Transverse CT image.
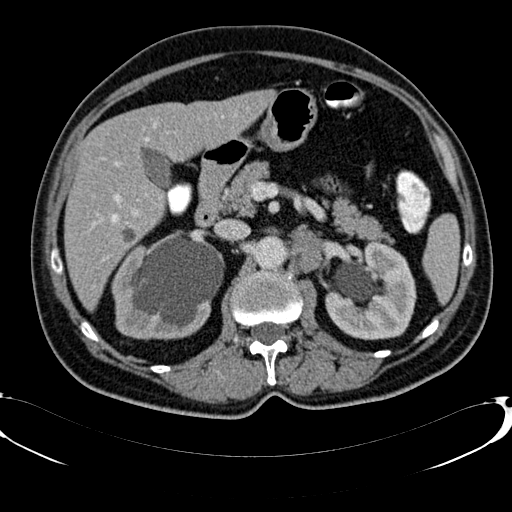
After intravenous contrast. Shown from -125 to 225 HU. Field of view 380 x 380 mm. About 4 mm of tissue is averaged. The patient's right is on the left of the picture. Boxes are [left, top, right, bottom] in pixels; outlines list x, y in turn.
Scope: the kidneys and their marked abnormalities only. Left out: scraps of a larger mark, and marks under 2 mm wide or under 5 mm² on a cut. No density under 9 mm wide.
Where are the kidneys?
Right kidney tissue: outline [138, 246, 145, 247, 149, 254, 145, 258, 142, 267, 133, 281, 130, 300, 139, 309, 146, 311, 149, 314, 159, 314, 166, 323, 176, 324, 180, 327, 188, 323, 194, 317, 198, 308, 203, 303, 208, 303, 210, 305, 210, 312, 205, 322, 192, 336, 183, 339, 136, 339, 123, 334, 117, 327, 115, 301, 112, 294, 112, 286, 116, 278, 118, 269, 120, 268, 126, 257, 132, 250], cut through its interpolar region. Left kidney tissue: outline [371, 243, 388, 245, 389, 247, 395, 249, 398, 253, 400, 253, 406, 259, 412, 277, 414, 278, 416, 290, 414, 314, 412, 315, 410, 325, 408, 326, 406, 331, 399, 337, 384, 338, 383, 340, 364, 340, 363, 338, 353, 337, 352, 335, 346, 334, 343, 330, 341, 330, 339, 327, 335, 325, 331, 321, 330, 316, 326, 310, 325, 299, 326, 295, 330, 291, 337, 291, 343, 298, 352, 300, 354, 306, 362, 311, 367, 310, 369, 308, 373, 296, 380, 296, 384, 294, 384, 280, 378, 275, 373, 275, 371, 269, 368, 267, 368, 264, 366, 263, 365, 248, 366, 245]; the slice crosses its interpolar region.
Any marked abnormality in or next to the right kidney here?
None to list on this cut.
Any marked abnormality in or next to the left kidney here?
No. No abnormality is recorded in the left kidney on this cut.